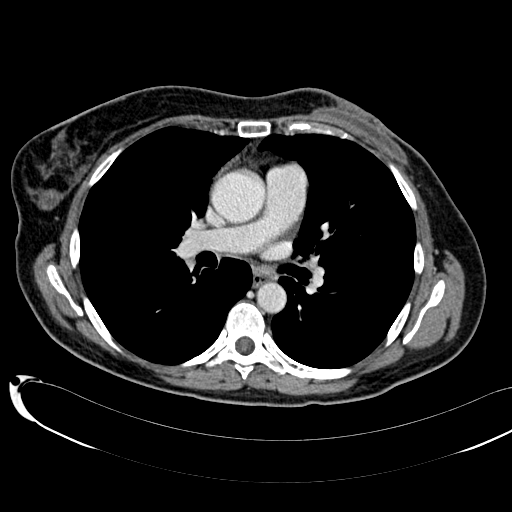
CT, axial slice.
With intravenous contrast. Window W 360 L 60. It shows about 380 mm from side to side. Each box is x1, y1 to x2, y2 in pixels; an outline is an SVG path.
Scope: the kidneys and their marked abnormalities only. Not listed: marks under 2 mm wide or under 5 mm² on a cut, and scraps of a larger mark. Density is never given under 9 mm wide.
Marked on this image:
This slice is roughly 13 cm above the level of the kidneys and shows no kidney.